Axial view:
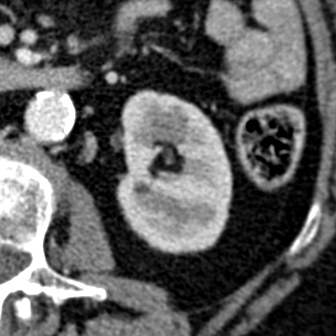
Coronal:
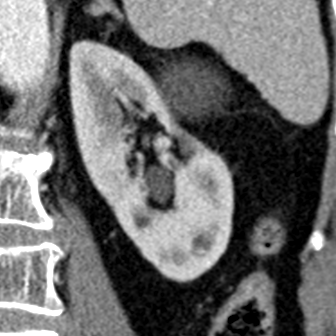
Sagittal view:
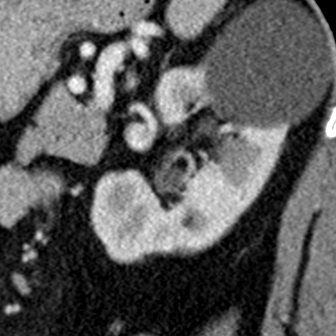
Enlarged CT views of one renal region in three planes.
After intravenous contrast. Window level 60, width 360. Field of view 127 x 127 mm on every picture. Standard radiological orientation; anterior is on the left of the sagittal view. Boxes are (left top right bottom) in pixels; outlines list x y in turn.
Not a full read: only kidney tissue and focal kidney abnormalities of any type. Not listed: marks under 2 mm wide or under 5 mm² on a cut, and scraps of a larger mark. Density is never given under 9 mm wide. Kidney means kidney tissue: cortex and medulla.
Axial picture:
The left renal parenchyma is at (115 86 235 256).
- The left kidney has a focal abnormality of 7 x 5 mm, medial part, at (129 180 152 197).
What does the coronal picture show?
Left kidney tissue: outline (86 43 114 50 133 61 158 87 164 101 179 113 178 118 184 129 201 139 210 150 215 152 221 158 229 172 234 196 232 232 227 247 222 253 220 259 210 269 195 280 188 282 170 280 148 262 137 248 135 242 121 226 112 206 91 180 83 164 75 137 75 126 72 118 72 108 70 102 70 51 74 47).
- The left kidney has a focal abnormality of 8 x 6 mm, medial part, at (130 209 152 232).
- The left kidney has a focal abnormality of 28 x 19 mm, lateral part, outline (180 62 197 64 202 67 210 68 222 75 230 87 229 103 206 114 190 114 167 105 163 101 160 91 160 75 163 68).
- Focal abnormality of the left kidney, lateral part, 8 x 6 mm, at (190 233 216 251).
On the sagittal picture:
Left kidney tissue: in two parts, outline (226 116 254 127 274 127 279 125 289 125 284 145 279 153 277 162 263 185 260 193 250 206 226 233 212 244 202 249 194 251 176 250 167 253 153 253 136 261 119 261 110 256 98 238 91 222 93 196 98 183 110 174 127 171 135 172 145 180 163 209 167 210 173 208 190 189 197 172 212 161 231 140 236 138 237 136 227 123 225 118) and outline (203 64 207 82 206 101 203 103 198 102 194 107 187 105 184 109 184 116 181 122 161 117 156 100 158 87 164 75 175 69 190 70).
The left kidney has a focal abnormality of 7 x 5 mm, at (179 210 198 232).
Left renal focal abnormality, outline (264 0 292 0 307 9 312 14 327 38 333 64 333 72 331 83 326 93 320 103 309 113 286 125 276 127 251 127 219 112 208 103 204 66 218 37 235 17 248 7); cut off by the picture's edge.
The focal abnormality at (129 180 152 197) (axial), (130 209 152 232) (coronal) and (179 210 198 232) (sagittal) is one and the same: left kidney, 7 mm wide, 6 mm deep and 7 mm tall on these cuts.